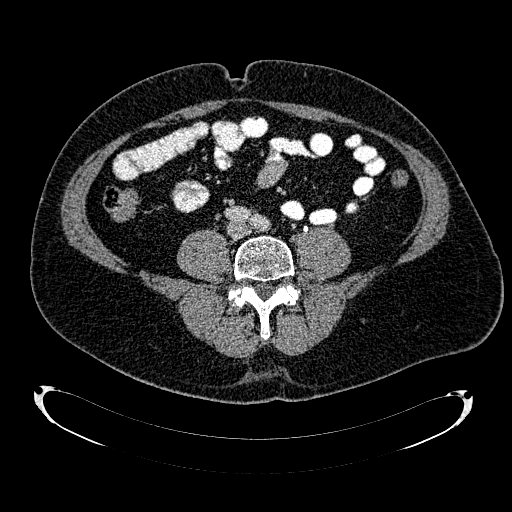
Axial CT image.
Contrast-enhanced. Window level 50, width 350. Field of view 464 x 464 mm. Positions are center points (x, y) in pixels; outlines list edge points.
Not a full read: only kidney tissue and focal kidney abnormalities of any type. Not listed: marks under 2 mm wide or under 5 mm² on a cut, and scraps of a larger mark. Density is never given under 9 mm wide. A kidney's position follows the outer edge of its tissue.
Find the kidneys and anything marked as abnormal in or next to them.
This slice is about 3 cm below the level of the kidneys and shows no kidney.